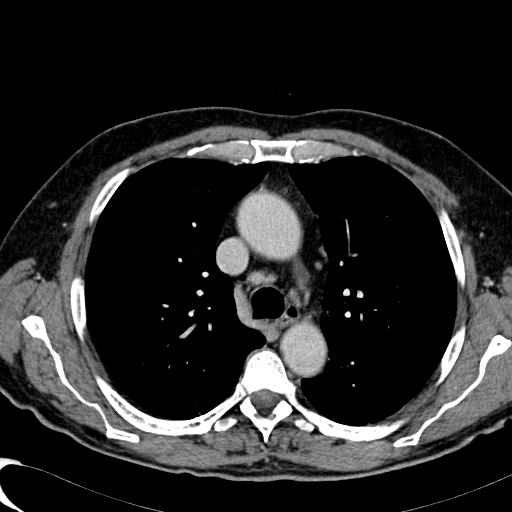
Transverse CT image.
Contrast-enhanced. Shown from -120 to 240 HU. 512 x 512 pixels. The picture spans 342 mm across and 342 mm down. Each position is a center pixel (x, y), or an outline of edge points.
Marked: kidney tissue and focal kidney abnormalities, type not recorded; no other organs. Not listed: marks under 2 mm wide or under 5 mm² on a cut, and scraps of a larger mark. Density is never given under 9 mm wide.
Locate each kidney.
The slice lies above the level of the kidneys, by roughly 18 cm; no kidney tissue is cut.
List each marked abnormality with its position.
None.